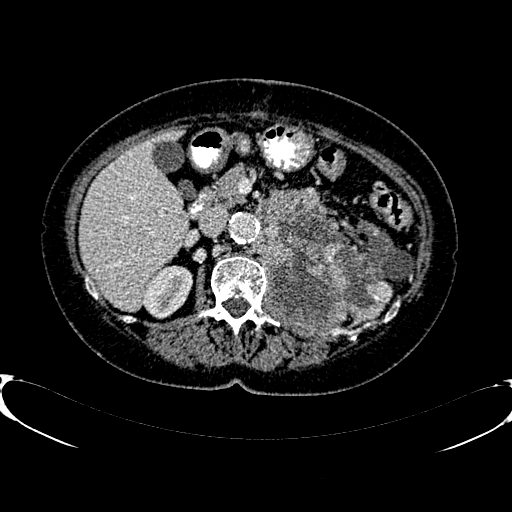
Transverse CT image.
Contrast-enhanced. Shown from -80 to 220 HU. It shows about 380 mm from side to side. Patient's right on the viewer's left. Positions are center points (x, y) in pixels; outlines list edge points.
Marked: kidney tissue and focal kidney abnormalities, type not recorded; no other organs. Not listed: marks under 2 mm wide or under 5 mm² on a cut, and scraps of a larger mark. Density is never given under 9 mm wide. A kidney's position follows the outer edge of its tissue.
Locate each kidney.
Right kidney tissue: outline (168, 267) (186, 268) (193, 275) (193, 284) (191, 285) (191, 290) (189, 295) (187, 296) (185, 303) (177, 311) (169, 315) (168, 317) (160, 319) (155, 318) (153, 315) (148, 313) (147, 308) (144, 305) (144, 294) (146, 293) (148, 284) (152, 281) (152, 279) (160, 271), at the level of its upper pole. No left kidney on this image.
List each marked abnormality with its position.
The right kidney shows no marked focal abnormality here.